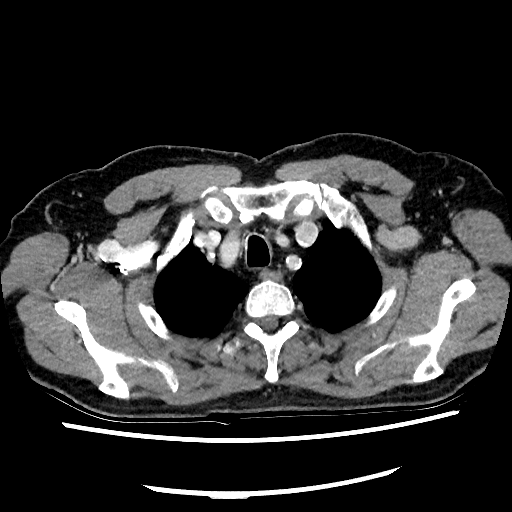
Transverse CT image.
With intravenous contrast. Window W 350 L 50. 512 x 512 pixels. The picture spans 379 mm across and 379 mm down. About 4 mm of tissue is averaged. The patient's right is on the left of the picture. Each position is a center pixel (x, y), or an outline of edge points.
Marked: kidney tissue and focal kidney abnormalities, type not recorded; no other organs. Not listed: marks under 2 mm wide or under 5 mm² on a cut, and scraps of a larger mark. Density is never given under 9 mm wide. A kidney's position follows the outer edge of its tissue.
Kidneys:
The slice lies above the level of the kidneys, by roughly 26 cm; no kidney tissue is cut.